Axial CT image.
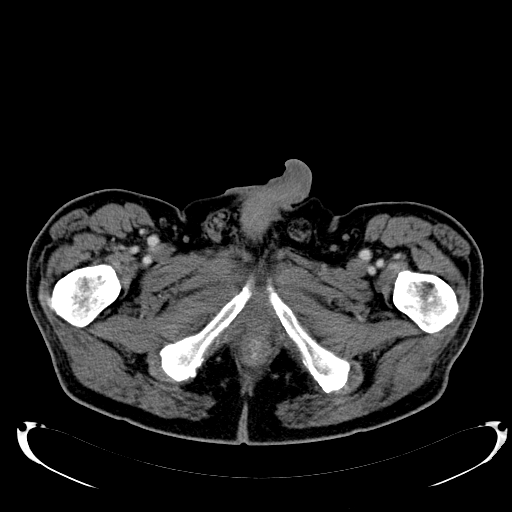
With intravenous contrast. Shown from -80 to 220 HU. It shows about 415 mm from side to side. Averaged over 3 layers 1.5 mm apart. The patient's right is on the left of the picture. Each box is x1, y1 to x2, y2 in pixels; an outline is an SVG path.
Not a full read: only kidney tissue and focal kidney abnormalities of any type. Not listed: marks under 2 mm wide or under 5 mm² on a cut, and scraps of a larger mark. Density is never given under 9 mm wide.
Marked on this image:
No kidney is on this slice, which lies about 21 cm below the level of the kidneys.